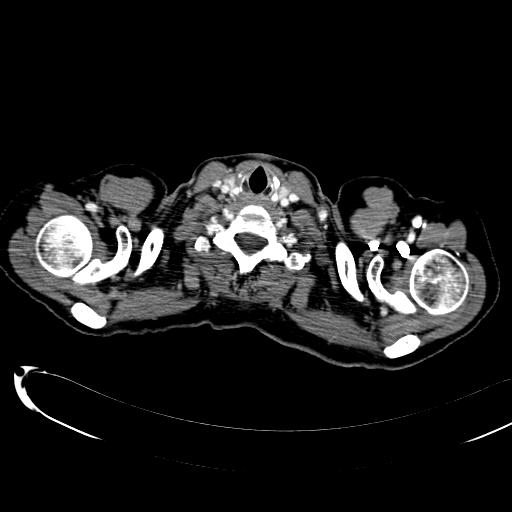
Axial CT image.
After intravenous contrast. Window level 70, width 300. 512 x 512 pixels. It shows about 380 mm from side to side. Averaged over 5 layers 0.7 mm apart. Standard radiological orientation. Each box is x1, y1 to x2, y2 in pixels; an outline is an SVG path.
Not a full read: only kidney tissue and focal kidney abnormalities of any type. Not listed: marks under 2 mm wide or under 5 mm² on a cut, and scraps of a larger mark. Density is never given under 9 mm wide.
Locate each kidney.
The slice lies above the level of the kidneys, by about 26 cm; no kidney tissue is cut.
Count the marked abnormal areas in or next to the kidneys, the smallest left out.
None.